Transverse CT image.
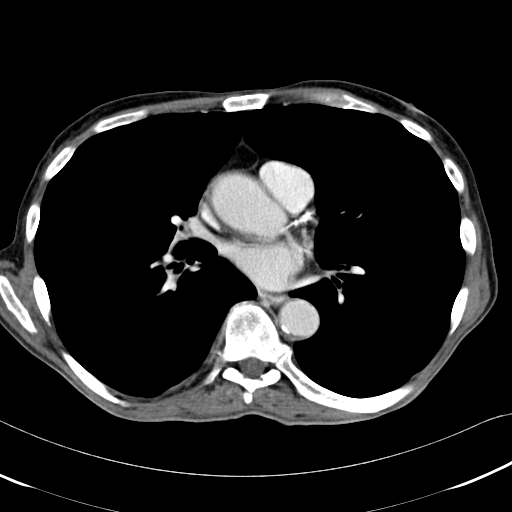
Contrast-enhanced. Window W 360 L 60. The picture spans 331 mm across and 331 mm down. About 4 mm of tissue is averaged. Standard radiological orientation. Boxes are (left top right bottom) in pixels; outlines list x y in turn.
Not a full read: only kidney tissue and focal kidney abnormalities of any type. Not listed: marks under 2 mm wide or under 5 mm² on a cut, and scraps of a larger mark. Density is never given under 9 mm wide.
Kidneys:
This slice is roughly 9 cm above the level of the kidneys and shows no kidney.